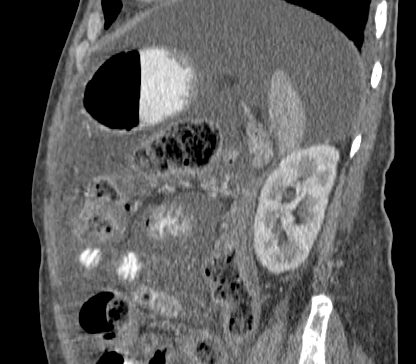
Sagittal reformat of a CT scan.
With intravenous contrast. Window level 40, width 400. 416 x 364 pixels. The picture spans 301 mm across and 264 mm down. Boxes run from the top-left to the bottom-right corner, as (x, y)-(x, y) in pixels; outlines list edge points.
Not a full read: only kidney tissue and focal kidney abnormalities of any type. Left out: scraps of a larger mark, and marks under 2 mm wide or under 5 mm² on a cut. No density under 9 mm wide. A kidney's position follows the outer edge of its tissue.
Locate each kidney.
Left kidney (253, 145)-(341, 275).
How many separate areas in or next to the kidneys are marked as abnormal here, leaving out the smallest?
None.
No focal abnormality is marked in the left kidney on this image.